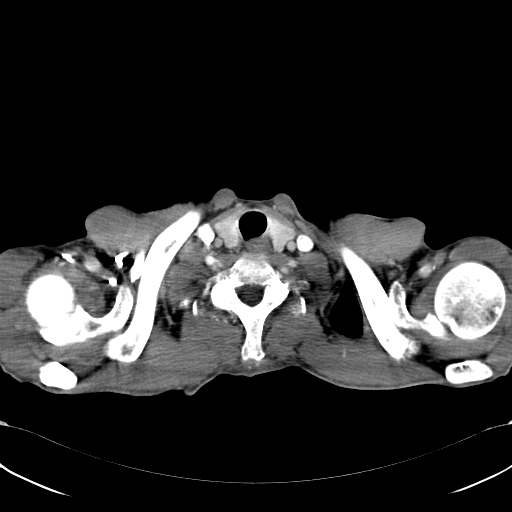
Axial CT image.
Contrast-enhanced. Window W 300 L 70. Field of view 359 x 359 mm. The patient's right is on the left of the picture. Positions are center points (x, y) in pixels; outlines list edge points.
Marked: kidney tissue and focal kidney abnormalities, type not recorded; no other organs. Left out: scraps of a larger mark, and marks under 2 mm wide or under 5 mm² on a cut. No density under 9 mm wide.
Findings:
This slice is about 32 cm above the level of the kidney and shows no kidney.